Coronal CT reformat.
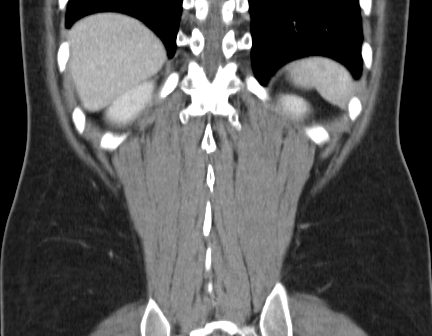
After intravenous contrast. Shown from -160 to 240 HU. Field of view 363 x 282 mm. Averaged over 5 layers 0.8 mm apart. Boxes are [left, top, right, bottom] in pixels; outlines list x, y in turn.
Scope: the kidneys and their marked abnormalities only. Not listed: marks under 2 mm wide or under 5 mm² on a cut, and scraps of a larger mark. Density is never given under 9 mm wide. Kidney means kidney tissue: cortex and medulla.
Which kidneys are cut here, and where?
Right kidney tissue: outline [141, 84, 150, 84, 155, 88, 152, 95, 153, 98, 144, 111, 133, 123, 127, 127, 113, 127, 110, 125, 107, 120, 106, 109, 119, 97, 129, 92, 135, 86]. Left kidney tissue: outline [290, 94, 296, 97, 302, 98, 308, 104, 309, 107, 308, 114, 306, 114, 302, 118, 294, 118, 283, 111, 281, 100, 283, 97, 288, 96].
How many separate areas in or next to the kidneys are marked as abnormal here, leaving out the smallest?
None.
No focal abnormality is marked in either kidney on this image.